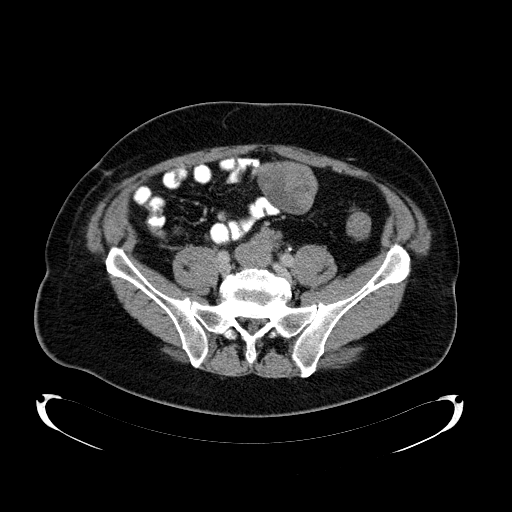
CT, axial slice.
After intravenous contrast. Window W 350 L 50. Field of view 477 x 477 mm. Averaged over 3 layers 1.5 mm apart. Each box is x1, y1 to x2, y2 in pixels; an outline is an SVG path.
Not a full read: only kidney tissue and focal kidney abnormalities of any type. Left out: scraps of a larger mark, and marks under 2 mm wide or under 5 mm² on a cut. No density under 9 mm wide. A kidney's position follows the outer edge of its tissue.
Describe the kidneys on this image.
The slice lies below the level of the kidneys, by about 9 cm; no kidney tissue is cut.